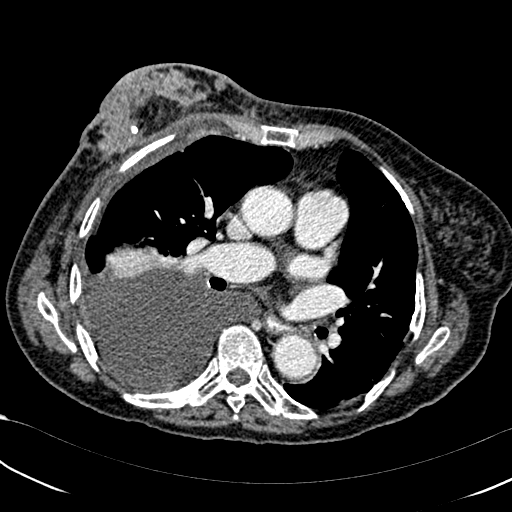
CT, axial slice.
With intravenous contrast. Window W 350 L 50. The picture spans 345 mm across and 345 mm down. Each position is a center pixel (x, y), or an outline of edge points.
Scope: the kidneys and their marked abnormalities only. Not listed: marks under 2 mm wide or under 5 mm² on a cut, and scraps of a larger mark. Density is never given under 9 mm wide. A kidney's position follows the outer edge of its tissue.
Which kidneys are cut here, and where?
No kidney is on this slice, which lies roughly 12 cm above the level of the kidney.
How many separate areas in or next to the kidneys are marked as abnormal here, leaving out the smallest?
None.